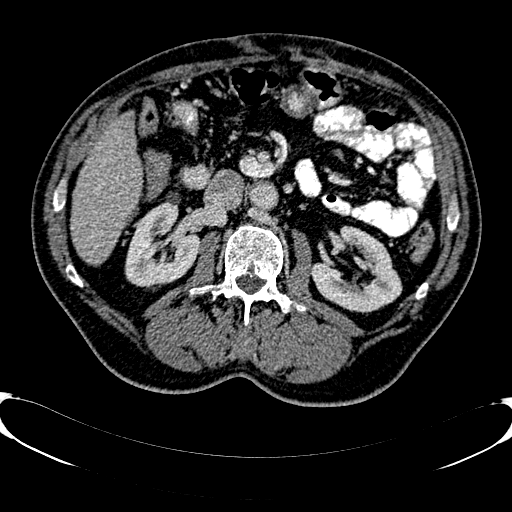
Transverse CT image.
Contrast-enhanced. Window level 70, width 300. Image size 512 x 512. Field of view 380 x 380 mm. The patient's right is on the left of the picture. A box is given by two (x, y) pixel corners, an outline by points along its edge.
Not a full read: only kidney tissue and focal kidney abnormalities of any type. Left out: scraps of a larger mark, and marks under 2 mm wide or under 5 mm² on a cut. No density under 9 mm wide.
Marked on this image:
Right kidney tissue: outline (166, 202) (170, 204) (178, 204) (178, 217) (170, 231) (158, 239) (159, 247) (153, 256) (154, 260) (159, 265) (164, 265) (171, 261) (176, 255) (176, 247) (178, 241) (182, 237) (191, 234) (199, 239) (199, 254) (197, 254) (197, 258) (189, 269) (179, 279) (175, 281) (159, 283) (150, 286) (140, 286) (134, 284) (126, 276) (127, 254) (129, 245) (132, 241) (132, 235) (140, 221) (146, 214) (159, 205) (164, 205). Left kidney tissue: outline (345, 225) (352, 226) (371, 235) (382, 242) (387, 247) (389, 255) (391, 255) (392, 267) (398, 272) (402, 283) (402, 292) (399, 298) (391, 305) (369, 312) (354, 312) (350, 309) (342, 308) (345, 306) (331, 301) (323, 296) (317, 290) (312, 276) (312, 266) (319, 262) (325, 263) (339, 270) (341, 273) (341, 278) (345, 282) (352, 285) (359, 287) (369, 287) (373, 283) (373, 280) (368, 275) (364, 254) (358, 247) (348, 243) (340, 235) (340, 229), at the level of its middle third.
| Finding and side | Description | Size on this cut | Attenuation | Position |
|---|---|---|---|---|
| lesion, right kidney | anterior part | 11 by 11 mm | mean about 10 HU, close to water in density | (165, 189)-(182, 205) |
No lesion is recorded in the left kidney on this cut.